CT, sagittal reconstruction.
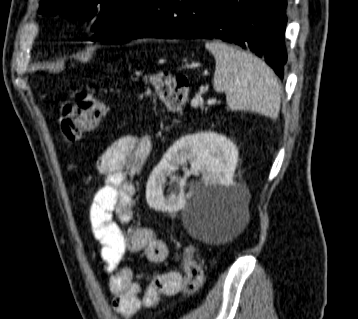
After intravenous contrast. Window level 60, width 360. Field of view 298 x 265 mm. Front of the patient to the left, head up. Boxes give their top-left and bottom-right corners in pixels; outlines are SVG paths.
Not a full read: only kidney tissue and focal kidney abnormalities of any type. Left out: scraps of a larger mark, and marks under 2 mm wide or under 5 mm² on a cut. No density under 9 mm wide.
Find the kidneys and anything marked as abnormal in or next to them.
Left kidney tissue: outline M197 132H214L219 133L221 135H225L232 139L237 146V164L234 171L235 176L233 180L235 185L229 186L227 184H187L185 187L190 195L186 199L184 211H176L174 213H161L150 207L147 201L145 191L149 177L157 164L166 154L170 146L177 139L184 137L186 135H194Z.
The left kidney has an abnormality of 64 x 61 mm, posterior part, outline M234 177H238L237 179L239 182L247 183L248 190L250 193L249 218L248 224L245 229L237 238L231 242L224 243L222 245H210L208 243H204L195 238H192L185 229L182 220L186 198L190 194L185 187L186 184H228L230 186H233L235 185L232 182Z; average density 5 HU, near water density.